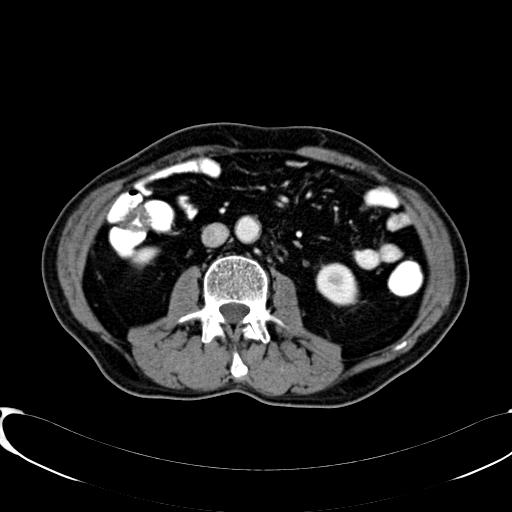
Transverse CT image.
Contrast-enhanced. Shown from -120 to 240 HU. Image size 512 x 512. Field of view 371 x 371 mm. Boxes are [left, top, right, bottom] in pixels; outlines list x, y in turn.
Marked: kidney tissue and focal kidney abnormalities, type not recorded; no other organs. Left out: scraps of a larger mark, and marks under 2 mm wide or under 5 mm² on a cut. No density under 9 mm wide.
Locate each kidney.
Right kidney tissue: [135, 245, 161, 267]; the slice crosses its lower pole. The left renal parenchyma is at [315, 262, 359, 307]; the slice crosses its lower pole.
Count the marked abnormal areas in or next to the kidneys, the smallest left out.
None.
No focal abnormality is marked in either kidney on this image.